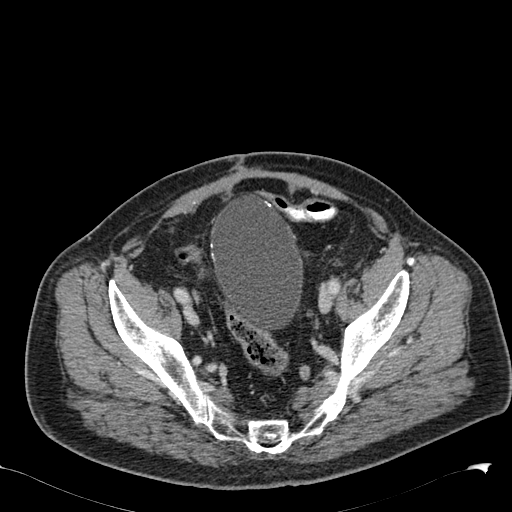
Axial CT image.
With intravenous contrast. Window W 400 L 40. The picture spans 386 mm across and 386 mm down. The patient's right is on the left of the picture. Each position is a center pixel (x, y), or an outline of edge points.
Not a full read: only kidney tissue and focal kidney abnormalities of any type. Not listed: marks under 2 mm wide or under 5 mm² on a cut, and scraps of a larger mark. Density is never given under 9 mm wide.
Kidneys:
This slice is roughly 9 cm below the level of the kidney and shows no kidney.